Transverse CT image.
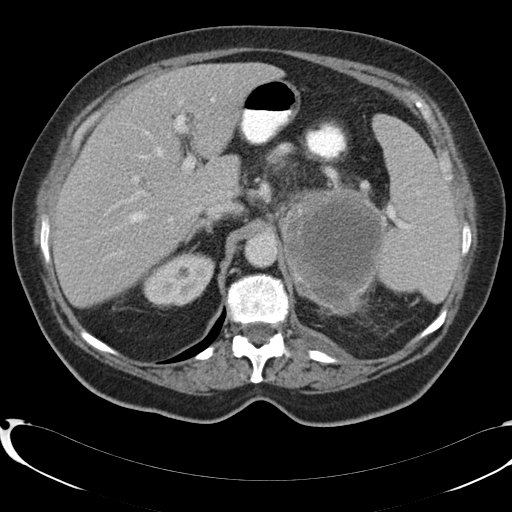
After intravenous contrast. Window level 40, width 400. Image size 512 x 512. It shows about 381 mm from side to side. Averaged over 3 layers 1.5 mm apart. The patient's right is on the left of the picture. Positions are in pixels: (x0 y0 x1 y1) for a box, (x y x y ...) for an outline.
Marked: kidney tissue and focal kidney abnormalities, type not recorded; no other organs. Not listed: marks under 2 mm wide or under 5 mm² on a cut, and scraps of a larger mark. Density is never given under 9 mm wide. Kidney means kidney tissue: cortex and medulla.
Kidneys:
The right renal parenchyma is at (143 253 216 307), at the level of its upper third. No left kidney tissue is outlined on this cut, only the mass.
The right kidney has a focal abnormality of 0.7 x 0.6 cm, at (179 267 190 277). Mass next to the left kidney, 9.1 x 7.6 cm, outline (319 190 343 190 370 202 379 212 385 224 385 235 376 262 376 268 373 277 369 285 360 296 350 306 343 310 325 308 315 302 310 293 299 281 292 270 288 261 288 256 285 247 285 226 288 213 291 207 301 197); more likely arising from the adrenal gland than from the kidney; average density 30 HU.
Summary: one marked focal abnormality and a mass next to the left kidney.